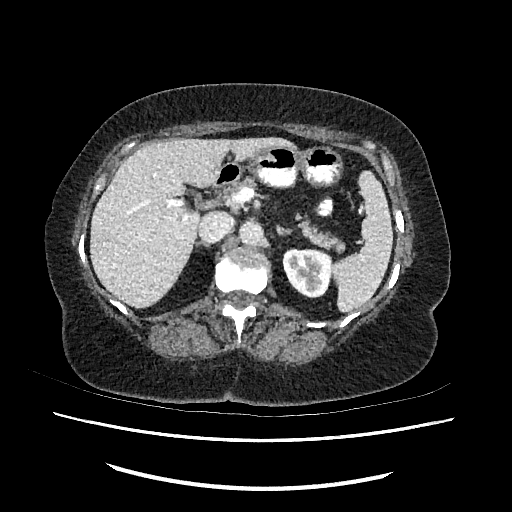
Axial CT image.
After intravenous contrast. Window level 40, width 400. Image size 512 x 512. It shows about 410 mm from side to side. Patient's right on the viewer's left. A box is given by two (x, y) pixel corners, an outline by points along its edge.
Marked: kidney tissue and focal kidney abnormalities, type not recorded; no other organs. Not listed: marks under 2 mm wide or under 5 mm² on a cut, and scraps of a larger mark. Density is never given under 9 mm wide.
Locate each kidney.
This cut lies at the very end of the right kidney. The left renal parenchyma is at (281, 248)-(334, 299); the slice crosses its upper third.
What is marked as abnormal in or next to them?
The left kidney shows no marked lesion here.